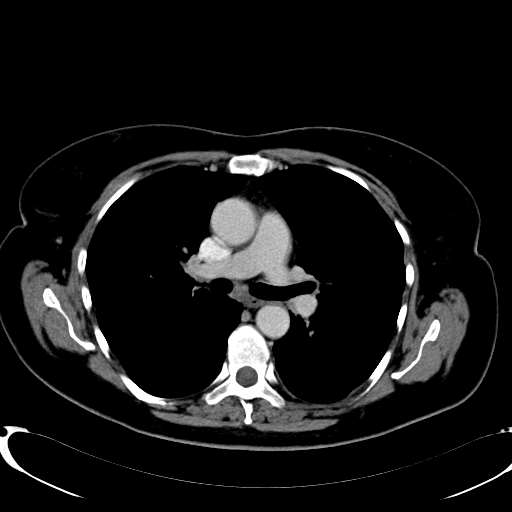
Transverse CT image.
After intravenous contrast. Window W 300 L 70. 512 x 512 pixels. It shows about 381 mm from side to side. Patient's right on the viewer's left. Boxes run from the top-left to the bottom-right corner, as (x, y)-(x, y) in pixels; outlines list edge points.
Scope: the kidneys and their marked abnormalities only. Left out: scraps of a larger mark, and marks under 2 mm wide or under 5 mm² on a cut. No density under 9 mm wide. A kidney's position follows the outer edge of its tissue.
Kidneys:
No kidney is on this slice, which lies roughly 15 cm above the level of the kidneys.